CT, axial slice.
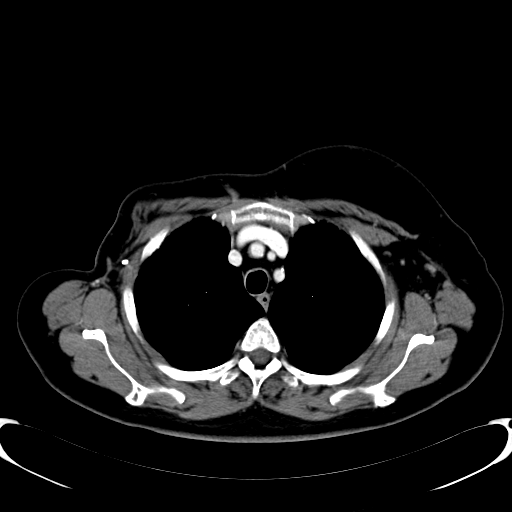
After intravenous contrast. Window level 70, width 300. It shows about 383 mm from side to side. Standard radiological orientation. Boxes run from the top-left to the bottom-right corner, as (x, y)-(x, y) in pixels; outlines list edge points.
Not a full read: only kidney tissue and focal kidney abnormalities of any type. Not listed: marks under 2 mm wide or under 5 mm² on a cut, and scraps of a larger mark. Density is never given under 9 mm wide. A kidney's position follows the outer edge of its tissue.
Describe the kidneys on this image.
No kidney is on this slice, which lies roughly 22 cm above the level of the kidneys.